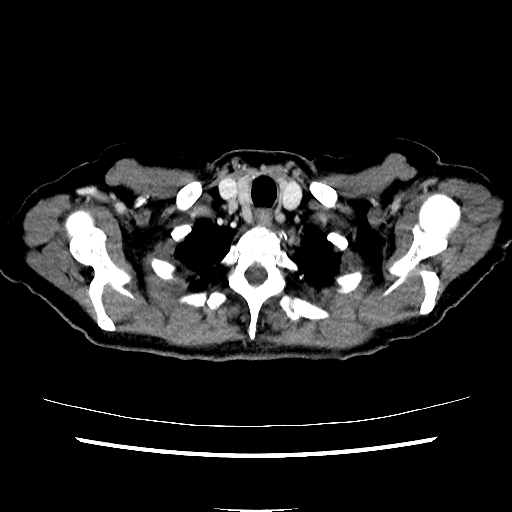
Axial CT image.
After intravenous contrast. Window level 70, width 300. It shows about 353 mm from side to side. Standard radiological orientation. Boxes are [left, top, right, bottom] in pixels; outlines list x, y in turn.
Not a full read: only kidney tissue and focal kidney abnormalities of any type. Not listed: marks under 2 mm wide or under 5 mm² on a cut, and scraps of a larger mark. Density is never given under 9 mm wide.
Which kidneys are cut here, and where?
The slice lies above the level of the kidneys, by about 24 cm; no kidney tissue is cut.
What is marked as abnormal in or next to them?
None.